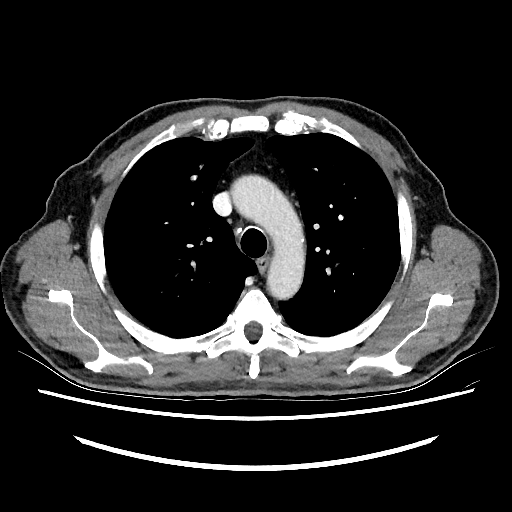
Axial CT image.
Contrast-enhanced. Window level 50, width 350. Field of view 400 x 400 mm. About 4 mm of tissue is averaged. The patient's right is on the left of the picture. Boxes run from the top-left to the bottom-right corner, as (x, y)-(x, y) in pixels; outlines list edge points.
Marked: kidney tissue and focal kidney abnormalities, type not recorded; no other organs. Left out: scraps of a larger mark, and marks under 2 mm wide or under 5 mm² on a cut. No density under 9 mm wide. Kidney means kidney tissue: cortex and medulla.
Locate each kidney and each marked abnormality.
No kidney is on this slice, which lies about 17 cm above the level of the kidneys.